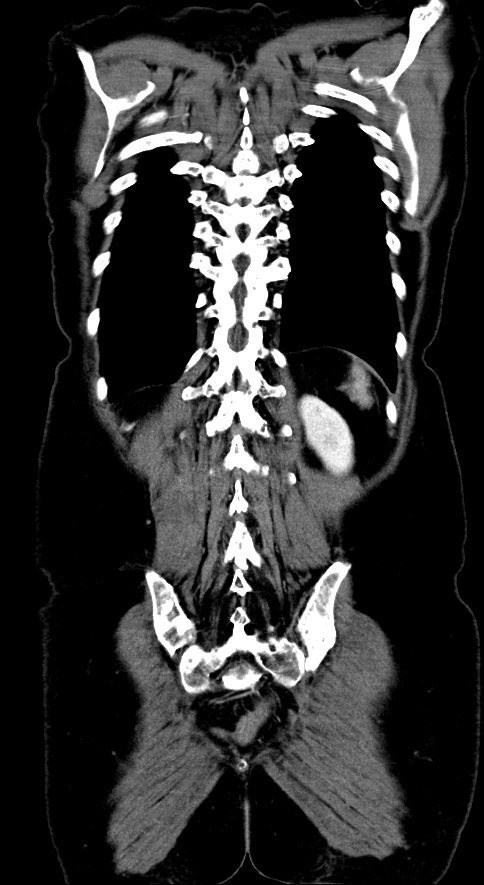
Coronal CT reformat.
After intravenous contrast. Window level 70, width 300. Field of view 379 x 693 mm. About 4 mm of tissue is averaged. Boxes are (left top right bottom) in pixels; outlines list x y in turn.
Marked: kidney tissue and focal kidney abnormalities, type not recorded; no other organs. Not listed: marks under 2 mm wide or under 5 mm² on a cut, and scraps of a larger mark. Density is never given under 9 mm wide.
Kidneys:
No right kidney on this image. Left kidney tissue: (300 395 355 475).
No focal abnormality is marked in the left kidney on this image.